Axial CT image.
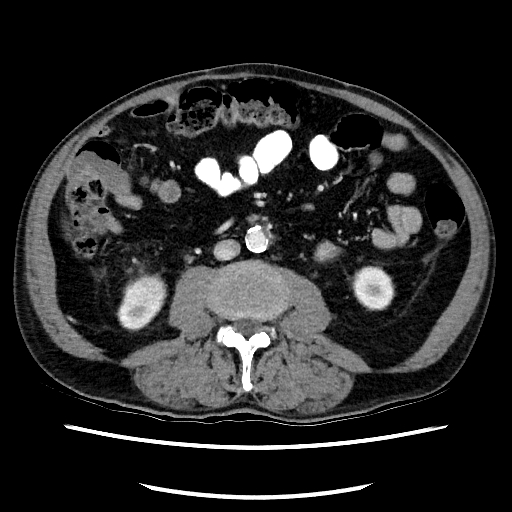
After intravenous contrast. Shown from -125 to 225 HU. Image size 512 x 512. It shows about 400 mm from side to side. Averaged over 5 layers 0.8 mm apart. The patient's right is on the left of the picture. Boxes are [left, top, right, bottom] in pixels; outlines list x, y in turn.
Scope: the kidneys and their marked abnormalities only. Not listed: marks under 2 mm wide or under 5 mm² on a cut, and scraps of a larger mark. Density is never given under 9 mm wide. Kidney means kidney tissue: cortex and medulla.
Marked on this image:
Right kidney tissue: outline [146, 278, 157, 278, 164, 284, 166, 294, 163, 306, 154, 317, 154, 319, 143, 328, 136, 330, 124, 328, 122, 322, 119, 319, 119, 310, 125, 296, 127, 295, 128, 288, 136, 280], at the level of its lower pole. Left kidney tissue: outline [366, 266, 374, 266, 375, 268, 383, 270, 392, 279, 394, 288, 392, 301, 387, 307, 381, 308, 380, 310, 374, 310, 373, 308, 369, 308, 362, 305, 357, 300, 355, 290, 353, 289, 353, 283, 355, 282, 358, 271, 362, 268, 365, 268], at the level of its lower pole.
No focal abnormality is marked in the left kidney on this image.